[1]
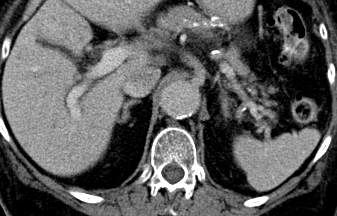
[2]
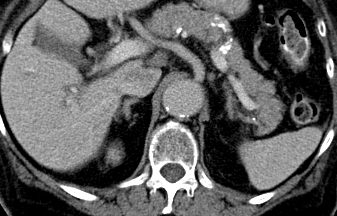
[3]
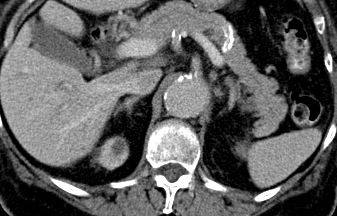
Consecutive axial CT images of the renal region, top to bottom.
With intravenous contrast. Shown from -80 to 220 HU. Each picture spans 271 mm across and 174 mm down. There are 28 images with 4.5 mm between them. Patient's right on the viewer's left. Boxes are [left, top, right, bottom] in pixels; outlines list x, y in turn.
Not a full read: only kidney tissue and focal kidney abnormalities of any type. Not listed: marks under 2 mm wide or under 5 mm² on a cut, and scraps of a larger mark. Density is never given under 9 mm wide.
Right kidney: first seen on image 2. Left kidney: first seen on image 3. Abnormality of the right kidney, upper pole, 11 mm, on image 3 at [90, 147, 103, 162]. Another abnormality on the right continues beyond image 3.
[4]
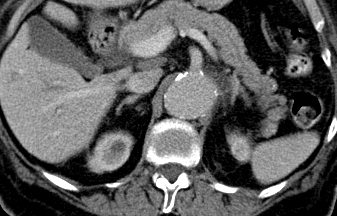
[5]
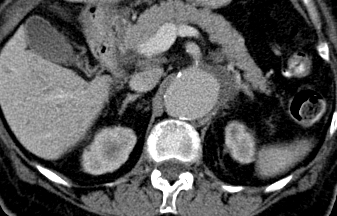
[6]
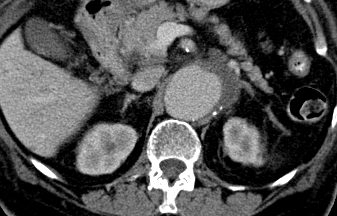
On image 4, right kidney [86, 129, 135, 174] and left kidney [226, 129, 252, 164]. 14 mm abnormality of the right kidney, upper pole, on images 2 to 4, widest on image 3 at [111, 137, 127, 156]; about 30 HU inside, hypodense to the adjacent parenchyma (95 HU). 7 mm abnormality of the left kidney, anteromedial upper pole, on image 5 at [230, 125, 239, 136]. Abnormality of the right kidney, lateral upper pole, 6 mm, on image 5 at [85, 146, 92, 153]. A further abnormality on the right goes on past image 6.
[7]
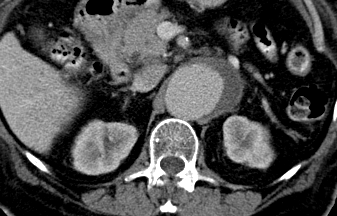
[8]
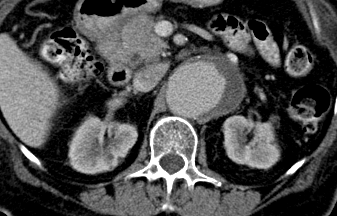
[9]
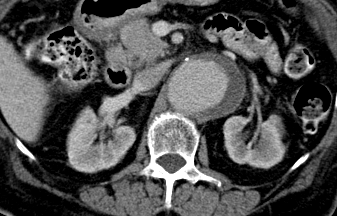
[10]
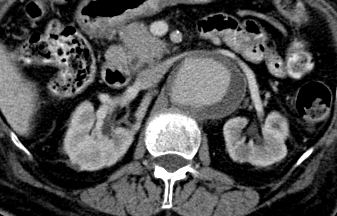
Image 9: right kidney [65, 105, 137, 175] and left kidney [222, 113, 288, 170]. 5 mm abnormality of the right kidney, medial upper pole, seen from image 6 to 7; on image 7 it is at [133, 130, 141, 138]. Abnormality of the left kidney, anterolateral part, at the junction of the interpolar region and upper pole, 6 mm, seen on image 8, [269, 115, 277, 123]. Abnormality of the right kidney, posteromedial upper pole, 6 mm, on image 8 at [107, 153, 115, 161]. Abnormality of the right kidney, posteromedial upper pole, 5 mm, seen on image 8, [107, 164, 115, 170]. 6 mm abnormality of the left kidney, medial upper pole, on image 8 at [220, 125, 226, 133]. 8 mm abnormality of the right kidney, posteromedial upper pole, seen from image 6 to 9; on image 8 it is at [116, 155, 126, 166]. 5 mm abnormality of the right kidney, anterior part, at the junction of the interpolar region and upper pole, on image 9 at [86, 119, 92, 124]. A further abnormality on the right goes on past image 10. A further abnormality on the left goes on past image 10.
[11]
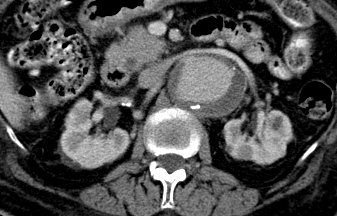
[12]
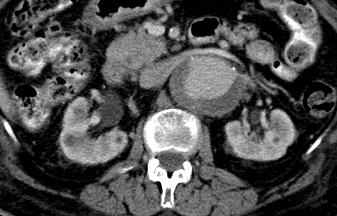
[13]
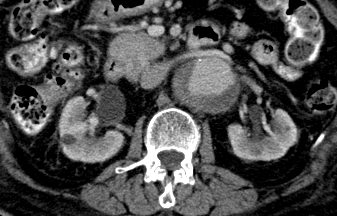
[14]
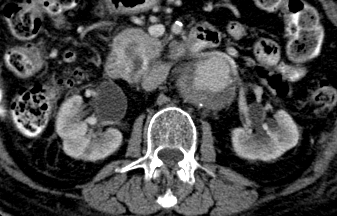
Image 11: right kidney outline [81, 98, 85, 98, 91, 105, 90, 118, 92, 124, 88, 132, 90, 135, 106, 136, 119, 128, 126, 131, 131, 136, 130, 143, 127, 148, 115, 161, 101, 166, 93, 167, 91, 169, 88, 167, 82, 167, 76, 161, 70, 158, 63, 150, 61, 143, 62, 134, 65, 128, 65, 121, 69, 111] and left kidney [222, 108, 294, 167]. The left kidney has an abnormality of 12 mm, anterolateral interpolar region, seen from image 10 to 11; on image 11 it is at [271, 115, 285, 131]. 7 mm abnormality of the right kidney, medial part, at the junction of the interpolar region and upper pole, seen on image 12, [114, 134, 124, 144]. Abnormality of the right kidney, anterior interpolar region, 6 mm, seen on image 12, [73, 108, 82, 113]. The left kidney has an abnormality of 6 mm, lateral interpolar region, seen on image 12, [272, 137, 281, 143]. The right kidney has an abnormality of 27 mm, posterolateral part, at the junction of the interpolar region and upper pole, on images 10 to 12, widest on image 11 at [56, 141, 81, 171]; average density 5 HU, lower than the kidney tissue beside it (about 120 HU). Abnormality of the left kidney, medial part, at the junction of the interpolar region and upper pole, 5 mm, on images 11 to 12, widest on image 12 at [226, 145, 234, 153]. 13 mm abnormality of the right kidney, lateral interpolar region, on images 12 to 13, widest on image 13 at [59, 133, 78, 147]; average density 10 HU, close to water in density, lower than the kidney tissue beside it (about 100 HU). Left renal abnormality, seen on image 13, [285, 126, 291, 132]; smaller than 5 mm in this plane. 6 mm abnormality of the right kidney, posterior interpolar region, on image 14 at [83, 147, 92, 156].
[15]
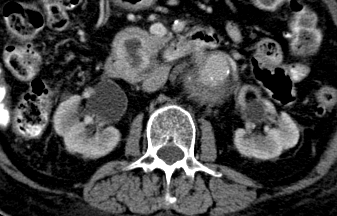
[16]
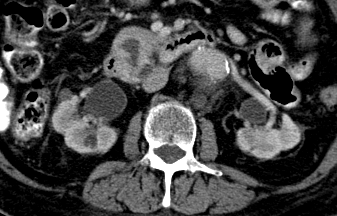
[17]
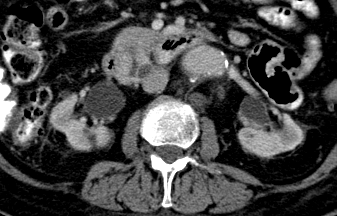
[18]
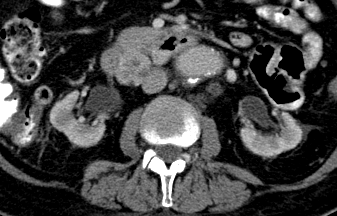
Image 17: right kidney outline [74, 94, 77, 95, 78, 101, 75, 106, 74, 113, 90, 126, 95, 123, 104, 124, 114, 134, 110, 144, 103, 149, 97, 149, 98, 141, 95, 135, 92, 135, 88, 139, 88, 141, 92, 150, 77, 150, 67, 144, 66, 136, 57, 130, 54, 124, 52, 129, 52, 123, 50, 120, 54, 108, 62, 100] and left kidney [236, 111, 306, 160]. 6 mm abnormality of the left kidney, medial interpolar region, seen on image 15, [242, 132, 251, 140]. 5 mm abnormality of the left kidney, posteromedial interpolar region, seen on image 16, [248, 145, 256, 151]. 7 mm abnormality of the left kidney, lateral part, at the junction of the lower pole and interpolar region, seen from image 15 to 16; on image 16 it is at [296, 124, 306, 133]. Abnormality of the right kidney, anterior part, at the junction of the lower pole and interpolar region, 15 mm, seen from image 15 to 17; on image 16 it is at [56, 87, 76, 105]; attenuation near 30 HU, hypodense to the adjacent parenchyma (105 HU). 8 mm abnormality of the left kidney, medial interpolar region, on image 17 at [248, 133, 256, 139]. Abnormality of the right kidney, posteromedial interpolar region, 14 mm, on images 16 to 17, widest on image 16 at [82, 133, 99, 150]; about 5 HU inside, darker than the nearby kidney tissue (about 85 HU).
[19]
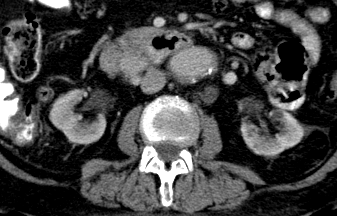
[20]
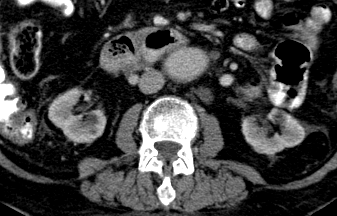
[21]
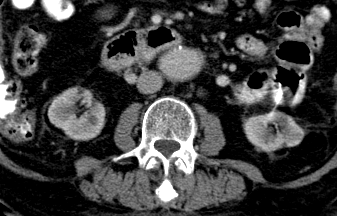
Image 19: right kidney [48, 88, 108, 147] and left kidney outline [283, 111, 294, 116, 298, 123, 301, 125, 303, 130, 303, 137, 300, 144, 288, 148, 287, 150, 283, 151, 277, 156, 269, 157, 257, 155, 245, 144, 243, 136, 240, 132, 241, 124, 244, 123, 247, 125, 255, 125, 248, 132, 248, 135, 250, 137, 252, 135, 252, 132, 256, 130, 256, 127, 259, 127, 262, 134, 274, 136, 276, 134, 279, 134, 281, 131, 282, 126, 280, 120, 283, 118]. 7 mm abnormality of the left kidney, anteromedial part, at the junction of the lower pole and interpolar region, on image 19 at [241, 115, 251, 125]. The left kidney has an abnormality of 8 mm, medial part, at the junction of the lower pole and interpolar region, seen on image 19, [247, 127, 257, 138]. Abnormality of the right kidney, posteromedial part, at the junction of the lower pole and interpolar region, 6 mm, on image 20 at [89, 129, 97, 136]. 7 mm abnormality of the right kidney, anterior lower pole, seen on image 21, [75, 84, 85, 94]. The left kidney has an abnormality of 12 mm, anterior lower pole, seen from image 19 to 21; on image 20 it is at [273, 109, 286, 125]. Abnormality of the left kidney, posterolateral lower pole, 6 mm, on image 21 at [280, 141, 289, 149]. Abnormality of the right kidney, medial part, at the junction of the lower pole and interpolar region, 8 mm, seen from image 20 to 21; on image 21 it is at [87, 114, 97, 126].
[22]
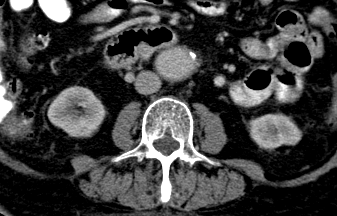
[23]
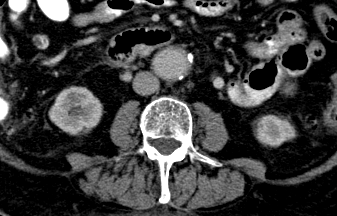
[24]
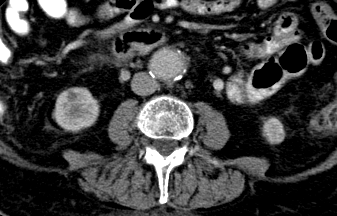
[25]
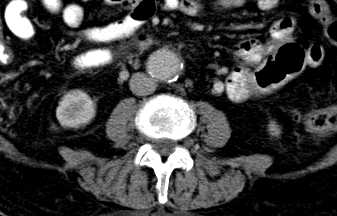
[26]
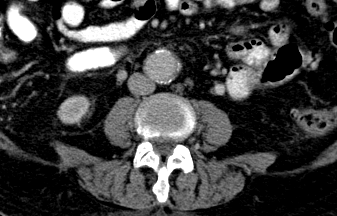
Image 25: right kidney [54, 88, 97, 131] and left kidney [267, 119, 282, 139]. The right kidney has an abnormality of 11 mm, posterior lower pole, on image 23 at [77, 125, 93, 136]. Abnormality of the right kidney, anterior lower pole, 8 mm, on image 24 at [67, 90, 78, 101]. The left kidney ends on image 25.
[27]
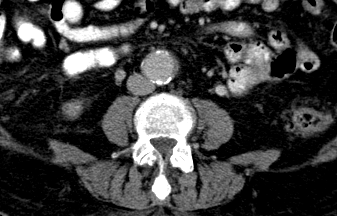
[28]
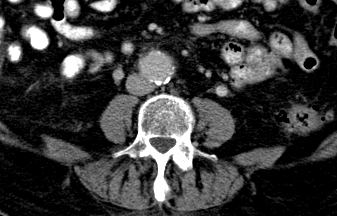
Images 27 to 28: no abnormality recorded. The right kidney ends on image 27.
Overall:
The right kidney measures about 13 cm from pole to pole (tissue volume about 130 mL), with 20 marked abnormalities seen on these images.
The left kidney measures about 10.5 cm from pole to pole (tissue volume about 100 mL), with 15 marked abnormalities seen on these images.